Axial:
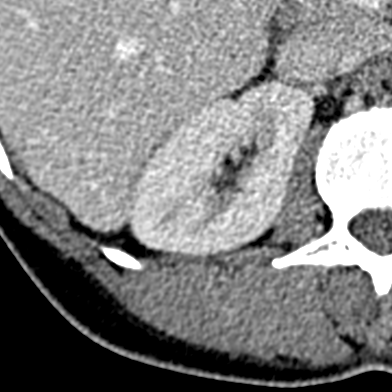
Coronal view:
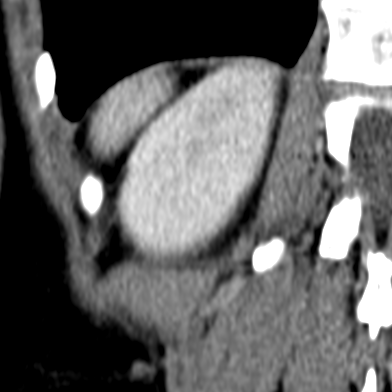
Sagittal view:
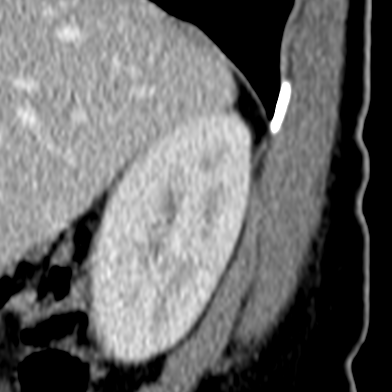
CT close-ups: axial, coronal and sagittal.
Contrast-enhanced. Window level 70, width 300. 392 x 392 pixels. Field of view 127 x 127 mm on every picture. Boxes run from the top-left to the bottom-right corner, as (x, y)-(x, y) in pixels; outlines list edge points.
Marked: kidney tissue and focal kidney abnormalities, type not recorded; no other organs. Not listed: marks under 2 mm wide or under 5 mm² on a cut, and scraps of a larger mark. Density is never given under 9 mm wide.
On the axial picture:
Right kidney tissue: (129, 78)-(316, 260).
No abnormality is recorded in the right kidney on this cut.
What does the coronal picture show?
Right kidney tissue: (119, 57)-(281, 255).
The right kidney shows no marked abnormality here.
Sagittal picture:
Right kidney tissue: (88, 114)-(255, 365).
The right kidney shows no marked abnormality here.